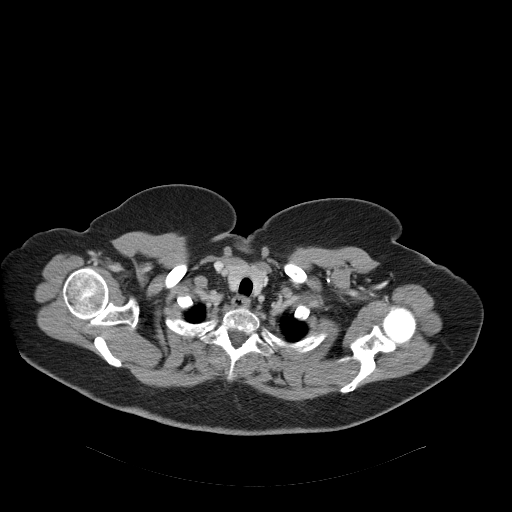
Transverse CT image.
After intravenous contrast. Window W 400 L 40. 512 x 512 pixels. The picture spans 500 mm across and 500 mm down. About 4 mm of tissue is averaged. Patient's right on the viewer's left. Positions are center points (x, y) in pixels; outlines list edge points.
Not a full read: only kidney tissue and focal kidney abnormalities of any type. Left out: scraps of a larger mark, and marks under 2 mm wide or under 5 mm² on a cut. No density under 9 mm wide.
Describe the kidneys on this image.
This slice is roughly 24 cm above the level of the kidneys and shows no kidney.